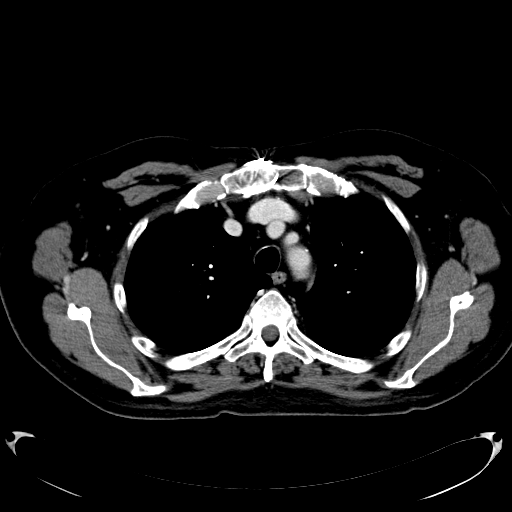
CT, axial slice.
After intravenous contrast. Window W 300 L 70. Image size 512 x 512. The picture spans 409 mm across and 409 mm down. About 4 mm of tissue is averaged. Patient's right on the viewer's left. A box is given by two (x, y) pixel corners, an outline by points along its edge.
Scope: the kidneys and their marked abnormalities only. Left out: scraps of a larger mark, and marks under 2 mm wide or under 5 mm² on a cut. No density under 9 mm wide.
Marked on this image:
The slice lies above the level of the kidneys, by roughly 19 cm; no kidney tissue is cut.